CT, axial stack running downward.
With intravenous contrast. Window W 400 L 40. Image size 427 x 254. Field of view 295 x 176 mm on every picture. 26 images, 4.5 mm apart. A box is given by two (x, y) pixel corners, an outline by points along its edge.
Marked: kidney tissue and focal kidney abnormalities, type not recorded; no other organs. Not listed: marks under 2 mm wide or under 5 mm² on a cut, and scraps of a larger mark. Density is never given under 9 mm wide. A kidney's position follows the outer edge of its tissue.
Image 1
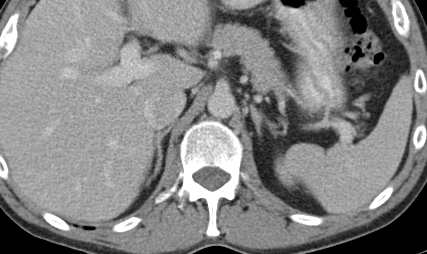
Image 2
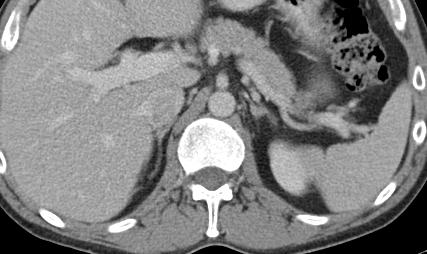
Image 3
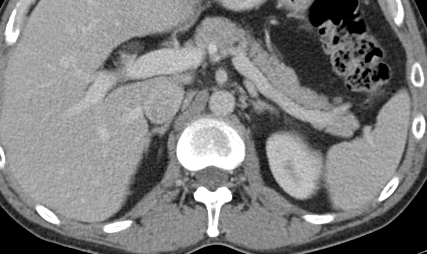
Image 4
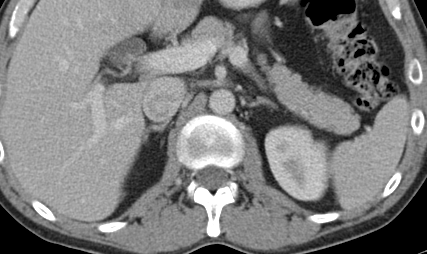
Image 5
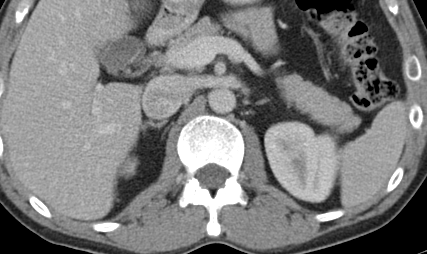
Left kidney: first seen on image 1. On image 3, left kidney (265, 132)-(323, 201). No lesion is marked on images 1 to 5.
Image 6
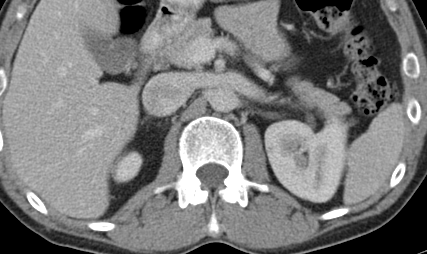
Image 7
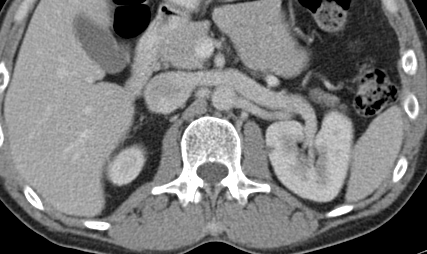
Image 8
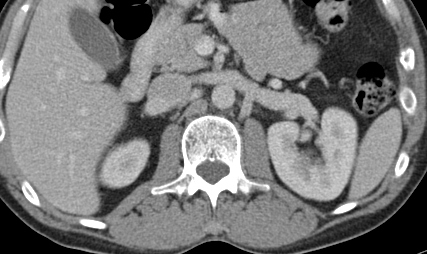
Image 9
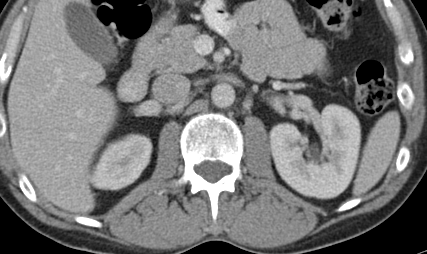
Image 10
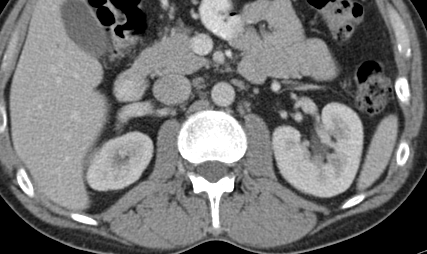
The right kidney comes into view on image 6. On image 7, right kidney (106, 145)-(146, 186) and left kidney (264, 110)-(355, 205). 5 x 4 mm lesion of the left kidney, medial upper third, on image 7 at (265, 145)-(275, 153).
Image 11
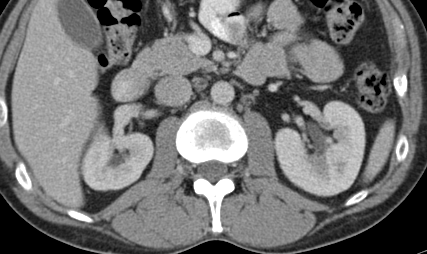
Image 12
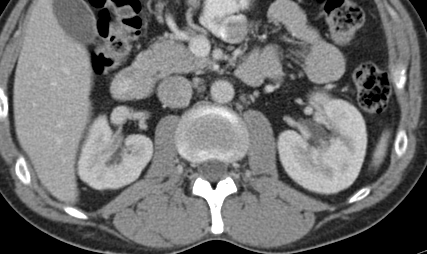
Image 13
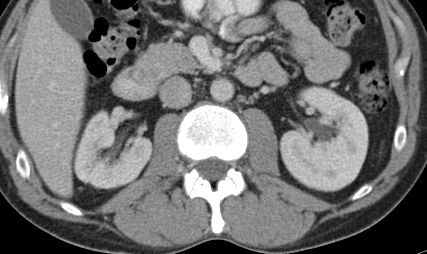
On image 13, right kidney (73, 110)-(154, 190) and left kidney (279, 86)-(371, 193). No lesion is marked on images 11 to 13.
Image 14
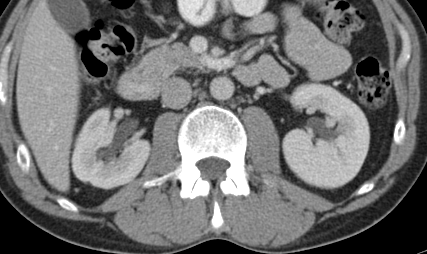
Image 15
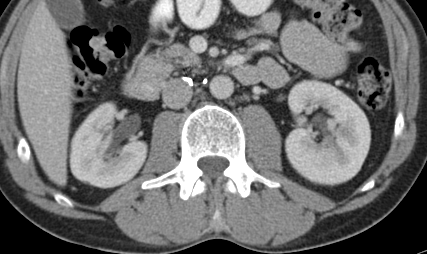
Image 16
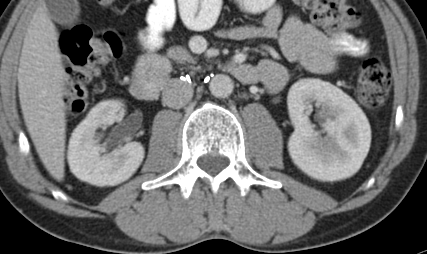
Image 16: right kidney (66, 97)-(146, 188) and left kidney (286, 77)-(374, 183). Images 14 to 16: no lesion recorded.
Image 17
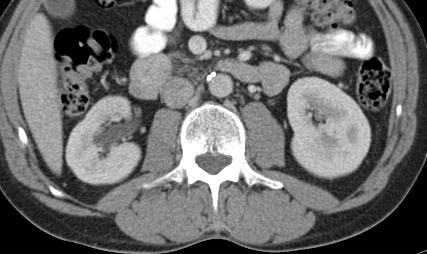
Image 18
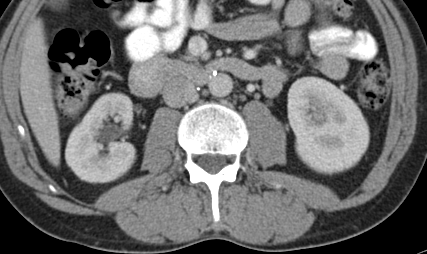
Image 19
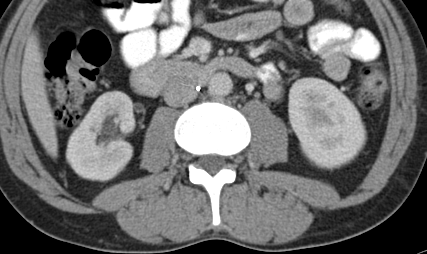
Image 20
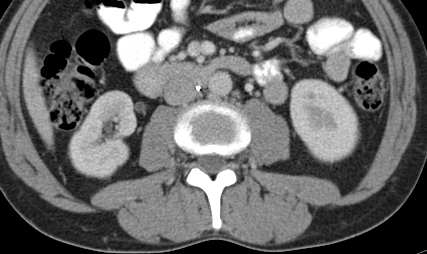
On image 18, right kidney (63, 91)-(137, 184) and left kidney (286, 75)-(371, 175). Lesion of the right kidney, anterolateral part, at the junction of the lower third and middle third, 6 x 5 mm, seen on image 19, (89, 127)-(97, 133).
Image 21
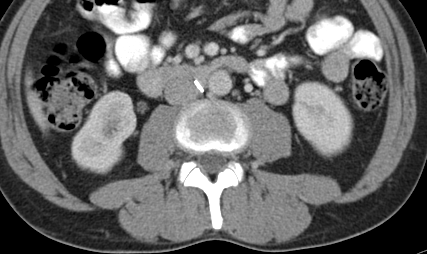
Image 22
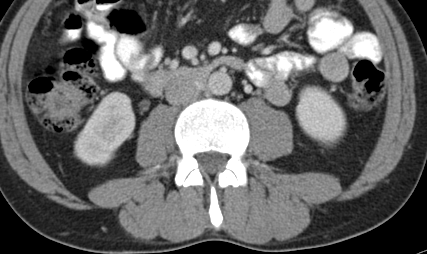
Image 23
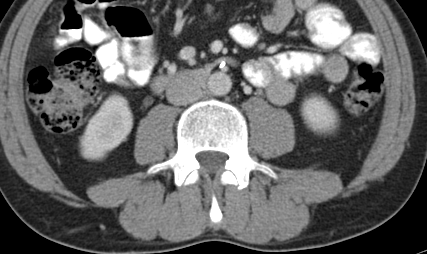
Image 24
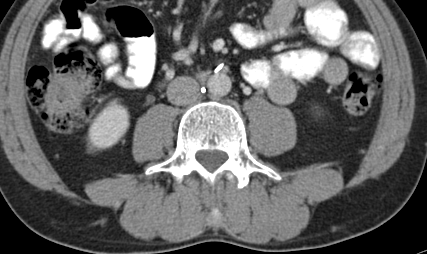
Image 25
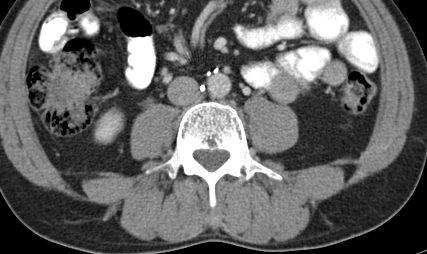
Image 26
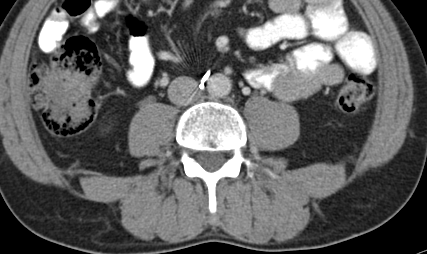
Images 21 to 26: no lesion recorded. Left kidney: last seen on image 23. Right kidney: last seen on image 25.
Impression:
The right kidney measures about 10 cm from pole to pole (tissue volume about 110 mL), with one marked lesion.
Left kidney: about 12 cm long, about 210 mL of kidney tissue, one marked lesion.